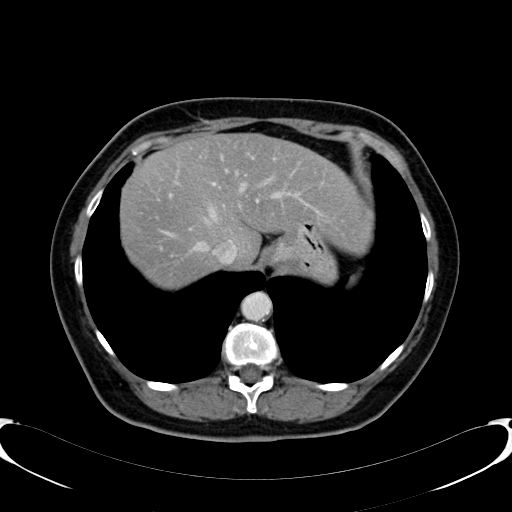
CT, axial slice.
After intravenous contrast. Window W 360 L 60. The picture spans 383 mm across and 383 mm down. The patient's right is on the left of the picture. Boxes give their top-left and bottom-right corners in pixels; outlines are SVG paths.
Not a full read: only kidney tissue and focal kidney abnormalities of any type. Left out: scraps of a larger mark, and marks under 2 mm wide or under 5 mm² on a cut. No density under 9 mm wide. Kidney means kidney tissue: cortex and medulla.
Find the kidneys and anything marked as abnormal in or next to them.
The slice lies above the level of the kidneys, by about 3 cm; no kidney tissue is cut.